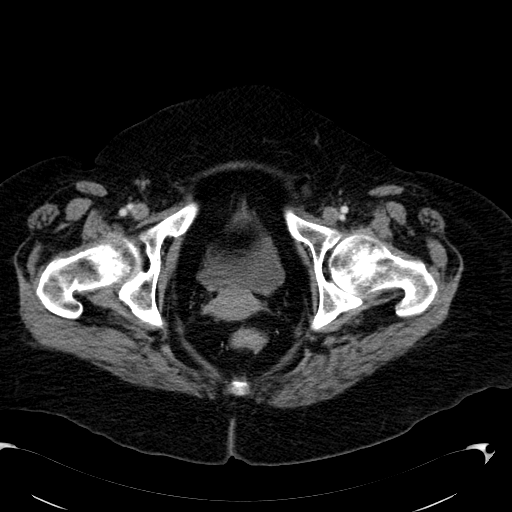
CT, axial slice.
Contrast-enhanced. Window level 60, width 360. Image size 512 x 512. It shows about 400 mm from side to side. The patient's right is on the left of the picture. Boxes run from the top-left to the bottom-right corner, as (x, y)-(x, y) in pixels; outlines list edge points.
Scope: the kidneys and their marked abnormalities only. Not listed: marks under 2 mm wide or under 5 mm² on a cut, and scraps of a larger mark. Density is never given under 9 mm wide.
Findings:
This slice is about 18 cm below the level of the kidneys and shows no kidney.